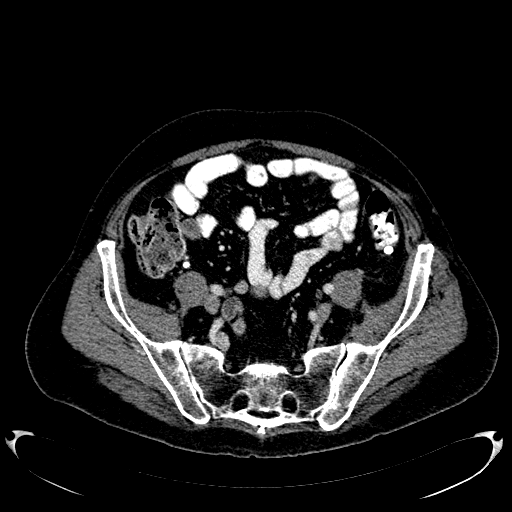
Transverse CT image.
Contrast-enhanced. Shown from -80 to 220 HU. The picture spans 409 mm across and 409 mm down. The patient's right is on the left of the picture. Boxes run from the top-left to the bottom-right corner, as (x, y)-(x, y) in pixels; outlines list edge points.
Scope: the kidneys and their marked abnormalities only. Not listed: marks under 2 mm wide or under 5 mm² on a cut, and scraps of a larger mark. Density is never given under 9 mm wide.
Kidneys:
No kidney is on this slice, which lies roughly 9 cm below the level of the kidneys.